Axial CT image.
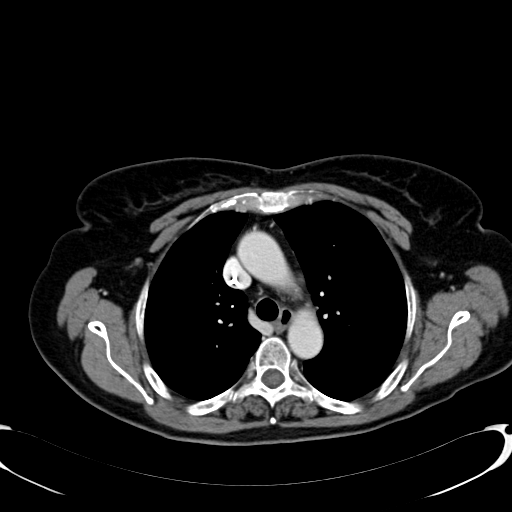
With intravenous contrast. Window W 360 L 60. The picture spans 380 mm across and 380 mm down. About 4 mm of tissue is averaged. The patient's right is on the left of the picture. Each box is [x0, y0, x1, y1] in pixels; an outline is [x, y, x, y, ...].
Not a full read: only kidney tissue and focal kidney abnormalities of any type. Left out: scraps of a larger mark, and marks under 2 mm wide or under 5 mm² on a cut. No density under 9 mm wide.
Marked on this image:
No kidney is on this slice, which lies about 18 cm above the level of the kidneys.